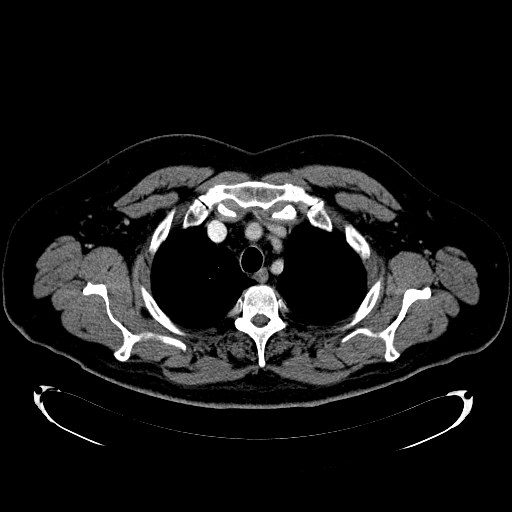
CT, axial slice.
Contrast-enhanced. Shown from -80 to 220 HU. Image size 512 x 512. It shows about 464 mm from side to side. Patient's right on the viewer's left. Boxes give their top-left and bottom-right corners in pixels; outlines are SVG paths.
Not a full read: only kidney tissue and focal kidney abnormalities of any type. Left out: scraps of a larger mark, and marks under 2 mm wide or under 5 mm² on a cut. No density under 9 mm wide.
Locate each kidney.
The slice lies above the level of the kidneys, by roughly 24 cm; no kidney tissue is cut.
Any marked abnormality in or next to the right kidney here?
No.
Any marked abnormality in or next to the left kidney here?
No.